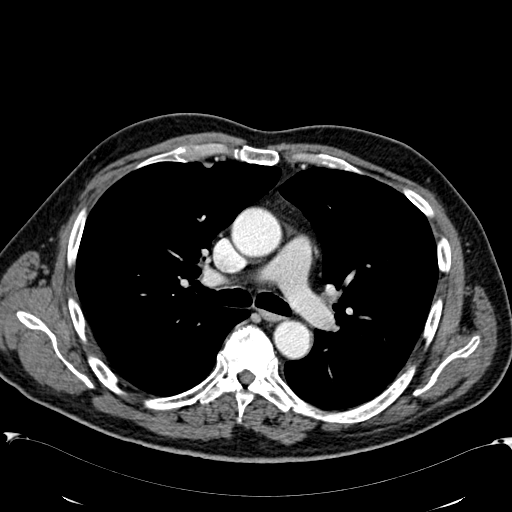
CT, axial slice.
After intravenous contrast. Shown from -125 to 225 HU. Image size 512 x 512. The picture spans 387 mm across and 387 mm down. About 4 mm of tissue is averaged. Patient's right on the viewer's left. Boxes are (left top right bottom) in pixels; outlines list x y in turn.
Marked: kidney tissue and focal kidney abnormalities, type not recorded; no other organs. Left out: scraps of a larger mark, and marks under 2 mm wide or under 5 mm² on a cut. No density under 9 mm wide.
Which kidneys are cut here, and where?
This slice is about 15 cm above the level of the kidneys and shows no kidney.
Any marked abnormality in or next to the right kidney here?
No.
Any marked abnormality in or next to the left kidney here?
No.